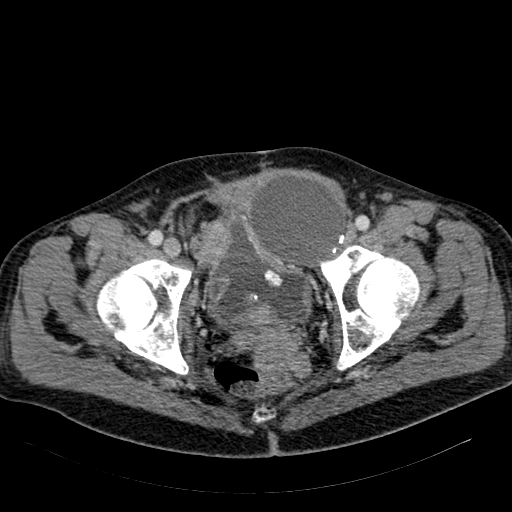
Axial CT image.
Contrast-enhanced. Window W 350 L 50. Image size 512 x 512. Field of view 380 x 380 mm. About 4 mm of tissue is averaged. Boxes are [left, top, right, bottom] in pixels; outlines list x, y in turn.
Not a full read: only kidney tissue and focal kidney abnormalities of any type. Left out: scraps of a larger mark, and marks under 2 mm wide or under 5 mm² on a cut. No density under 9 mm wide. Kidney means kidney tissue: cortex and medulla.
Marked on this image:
No kidney is on this slice, which lies about 15 cm below the level of the kidneys.